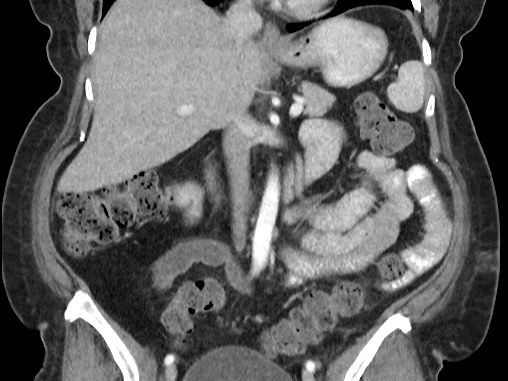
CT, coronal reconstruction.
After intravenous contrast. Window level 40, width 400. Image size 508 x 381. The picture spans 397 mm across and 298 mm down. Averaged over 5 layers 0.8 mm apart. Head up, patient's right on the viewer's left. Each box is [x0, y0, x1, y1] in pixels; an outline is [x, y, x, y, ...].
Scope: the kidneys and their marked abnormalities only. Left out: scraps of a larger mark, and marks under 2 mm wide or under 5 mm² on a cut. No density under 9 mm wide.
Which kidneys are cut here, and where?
Right kidney [175, 181, 203, 221]. The left kidney is not seen on this cut.
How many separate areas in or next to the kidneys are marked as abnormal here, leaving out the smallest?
None.
No focal abnormality is marked in the right kidney on this image.